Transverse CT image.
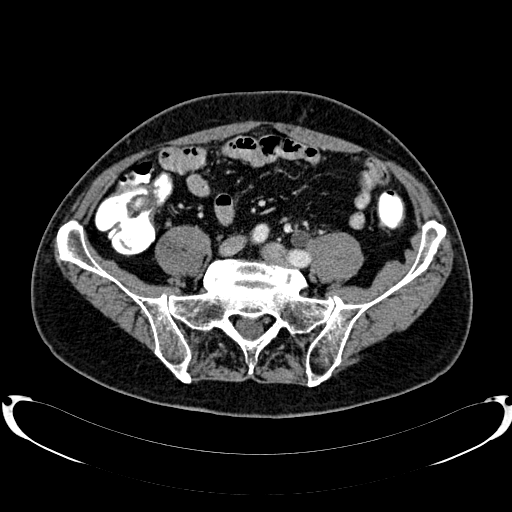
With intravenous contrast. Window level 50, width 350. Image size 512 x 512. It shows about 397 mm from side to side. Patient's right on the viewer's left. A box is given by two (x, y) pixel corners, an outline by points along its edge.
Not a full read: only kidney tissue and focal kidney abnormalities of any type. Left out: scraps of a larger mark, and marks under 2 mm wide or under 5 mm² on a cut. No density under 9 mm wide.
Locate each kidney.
This slice is roughly 5 cm below the level of the kidneys and shows no kidney.
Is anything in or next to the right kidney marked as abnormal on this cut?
No.
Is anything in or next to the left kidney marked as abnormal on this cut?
No.